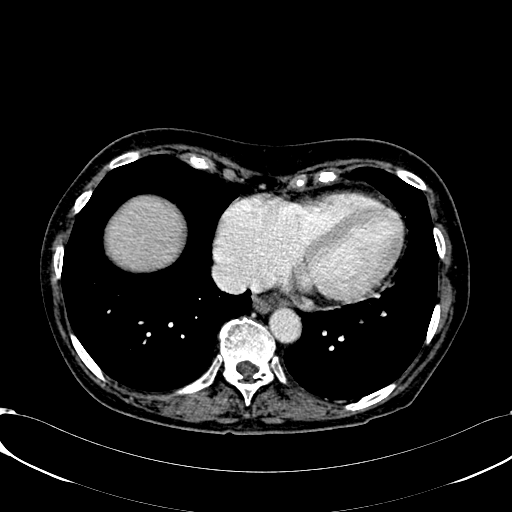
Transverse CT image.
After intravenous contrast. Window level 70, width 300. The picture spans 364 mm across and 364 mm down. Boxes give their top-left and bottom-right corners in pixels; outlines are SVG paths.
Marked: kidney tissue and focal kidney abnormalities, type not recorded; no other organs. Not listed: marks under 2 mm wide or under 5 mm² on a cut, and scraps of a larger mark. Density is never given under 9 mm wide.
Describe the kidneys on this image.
No kidney is on this slice, which lies about 9 cm above the level of the kidneys.